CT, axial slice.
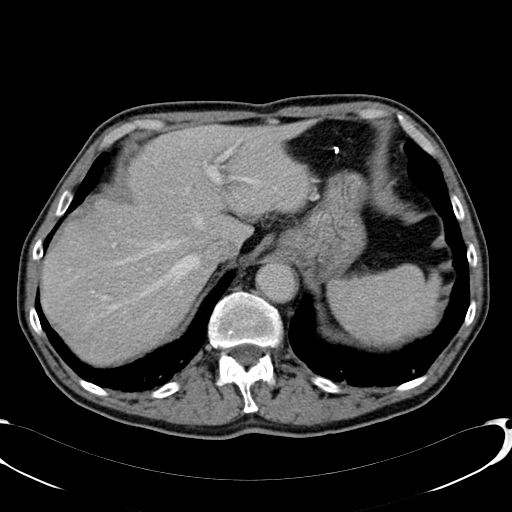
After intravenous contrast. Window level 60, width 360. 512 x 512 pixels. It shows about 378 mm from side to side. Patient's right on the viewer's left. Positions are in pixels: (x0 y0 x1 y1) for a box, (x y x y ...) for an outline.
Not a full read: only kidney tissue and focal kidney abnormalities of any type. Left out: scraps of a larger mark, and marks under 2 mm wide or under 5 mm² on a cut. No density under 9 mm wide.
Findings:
The slice lies above the level of the kidneys, by roughly 3 cm; no kidney tissue is cut.